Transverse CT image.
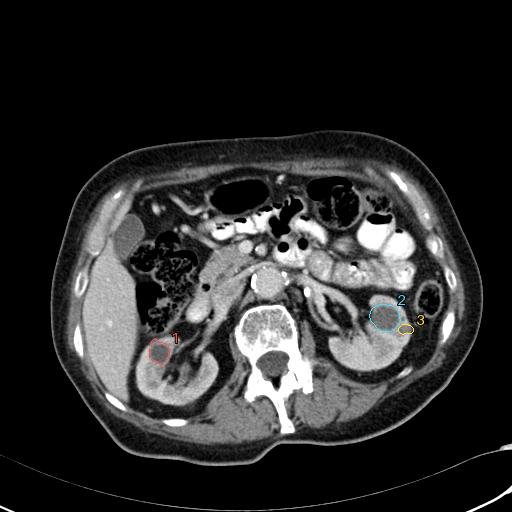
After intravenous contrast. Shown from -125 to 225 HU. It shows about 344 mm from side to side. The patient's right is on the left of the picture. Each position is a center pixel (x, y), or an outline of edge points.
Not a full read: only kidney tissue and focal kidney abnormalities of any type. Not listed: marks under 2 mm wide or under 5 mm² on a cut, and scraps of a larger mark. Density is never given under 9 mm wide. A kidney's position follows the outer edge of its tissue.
Right kidney tissue: in two parts, outline (152, 342) (153, 348) (151, 350) (151, 357) (157, 362) (165, 363) (164, 374) (162, 375) (162, 376) (168, 380) (175, 388) (181, 389) (188, 387) (191, 384) (191, 381) (196, 376) (199, 368) (204, 362) (205, 353) (210, 353) (216, 360) (216, 362) (218, 362) (219, 373) (215, 378) (214, 383) (198, 399) (180, 406) (164, 405) (161, 404) (163, 402) (159, 400) (152, 399) (151, 397) (146, 396) (138, 388) (137, 368) (144, 350) and center (167, 345). Left kidney tissue: outline (380, 295) (388, 296) (389, 298) (394, 299) (405, 310) (406, 315) (402, 317) (402, 319) (408, 319) (410, 325) (403, 326) (400, 329) (400, 331) (403, 333) (411, 332) (411, 338) (409, 339) (408, 344) (403, 348) (399, 357) (391, 365) (386, 366) (383, 369) (379, 369) (378, 371) (356, 371) (355, 369) (350, 369) (346, 366) (341, 365) (330, 353) (329, 338) (344, 338) (350, 342) (352, 342) (356, 336) (361, 336) (366, 332) (366, 324) (372, 320) (379, 328) (389, 331) (394, 328) (399, 321) (398, 314) (393, 308) (380, 306) (372, 310) (369, 307) (369, 301) (374, 296), at the level of its middle third.
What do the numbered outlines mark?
1. The right kidney has a lesion of 16 mm, anterolateral part, average density 10 HU, near water density, darker than the nearby kidney tissue (about 100 HU).
2. Lesion of the left kidney, anterior part, 19 mm, mean about 25 HU, darker than the nearby kidney tissue (about 110 HU).
3. The left kidney has a lesion of 8 mm, lateral part.
Marked but not outlined on the picture:
Lesion of the right kidney, at center (191, 406); seen only at its margin on this cut.